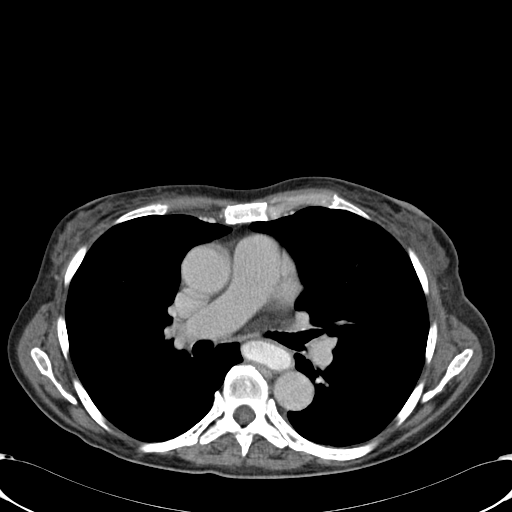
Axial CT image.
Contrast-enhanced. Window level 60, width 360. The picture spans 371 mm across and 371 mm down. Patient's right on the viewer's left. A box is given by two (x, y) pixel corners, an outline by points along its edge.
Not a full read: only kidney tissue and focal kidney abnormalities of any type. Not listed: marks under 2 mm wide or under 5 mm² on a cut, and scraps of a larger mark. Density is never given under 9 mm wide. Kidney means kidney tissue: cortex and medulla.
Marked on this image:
This slice is about 18 cm above the level of the kidneys and shows no kidney.